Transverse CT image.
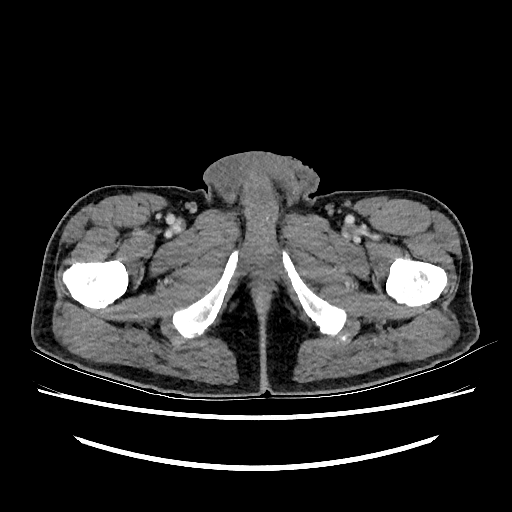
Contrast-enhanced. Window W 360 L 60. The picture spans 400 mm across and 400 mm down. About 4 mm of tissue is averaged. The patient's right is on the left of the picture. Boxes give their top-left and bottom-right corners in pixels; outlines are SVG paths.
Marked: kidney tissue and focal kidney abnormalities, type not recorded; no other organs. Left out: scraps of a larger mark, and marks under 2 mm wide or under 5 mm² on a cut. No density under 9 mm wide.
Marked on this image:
No kidney is on this slice, which lies roughly 23 cm below the level of the kidneys.